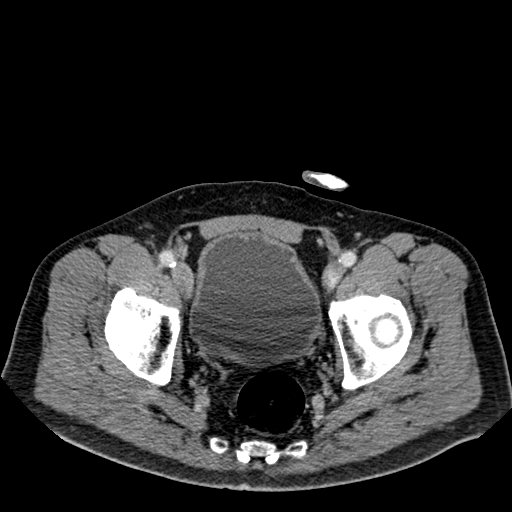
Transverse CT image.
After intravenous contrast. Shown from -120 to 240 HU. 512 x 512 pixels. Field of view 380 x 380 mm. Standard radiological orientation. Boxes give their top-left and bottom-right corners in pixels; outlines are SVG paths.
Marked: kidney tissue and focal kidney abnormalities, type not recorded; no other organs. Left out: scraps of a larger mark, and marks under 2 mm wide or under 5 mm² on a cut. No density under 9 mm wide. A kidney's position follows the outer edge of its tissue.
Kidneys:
This slice is about 13 cm below the level of the kidney and shows no kidney.